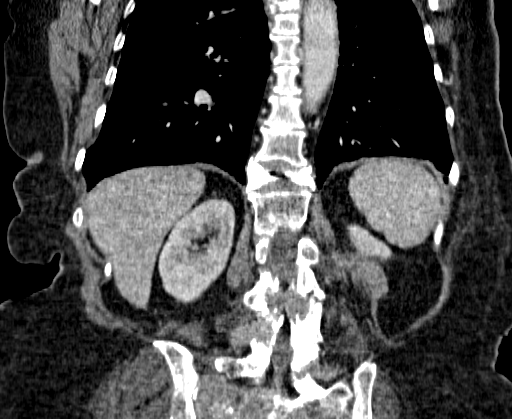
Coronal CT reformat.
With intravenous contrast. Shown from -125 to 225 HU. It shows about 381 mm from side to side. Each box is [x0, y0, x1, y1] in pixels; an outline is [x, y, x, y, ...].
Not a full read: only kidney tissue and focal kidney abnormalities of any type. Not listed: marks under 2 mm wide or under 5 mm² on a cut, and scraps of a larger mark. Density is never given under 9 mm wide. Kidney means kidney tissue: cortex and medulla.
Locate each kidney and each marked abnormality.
Right kidney tissue: [157, 198, 237, 302]. The left renal parenchyma is at [346, 226, 392, 258].
No focal abnormality is marked in either kidney on this image.